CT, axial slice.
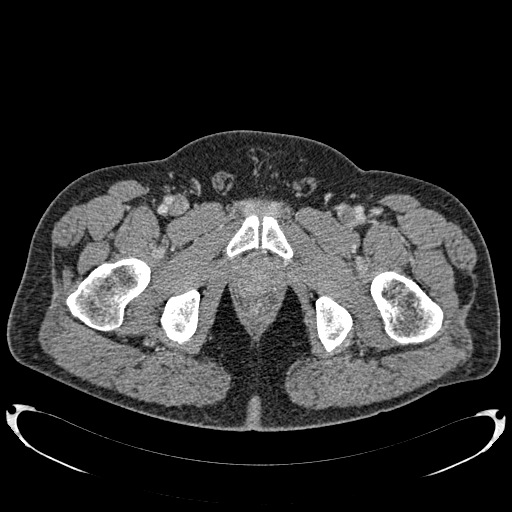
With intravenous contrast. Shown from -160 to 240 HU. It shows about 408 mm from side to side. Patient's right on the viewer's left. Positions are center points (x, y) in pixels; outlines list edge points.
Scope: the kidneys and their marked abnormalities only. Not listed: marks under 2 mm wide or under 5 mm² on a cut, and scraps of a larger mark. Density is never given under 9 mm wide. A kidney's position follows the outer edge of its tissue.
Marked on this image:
This slice is about 18 cm below the level of the kidneys and shows no kidney.